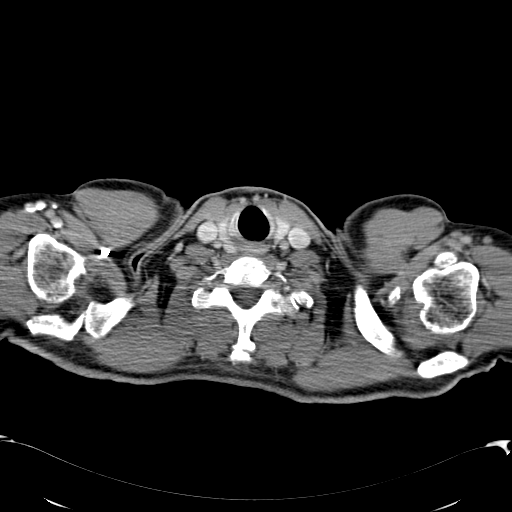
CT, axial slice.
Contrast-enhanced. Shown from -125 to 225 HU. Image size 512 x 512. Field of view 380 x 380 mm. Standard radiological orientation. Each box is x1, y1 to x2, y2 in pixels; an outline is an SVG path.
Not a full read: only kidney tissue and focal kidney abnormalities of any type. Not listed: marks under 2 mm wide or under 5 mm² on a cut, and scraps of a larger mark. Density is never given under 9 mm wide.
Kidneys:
The slice lies above the level of the kidneys, by about 27 cm; no kidney tissue is cut.